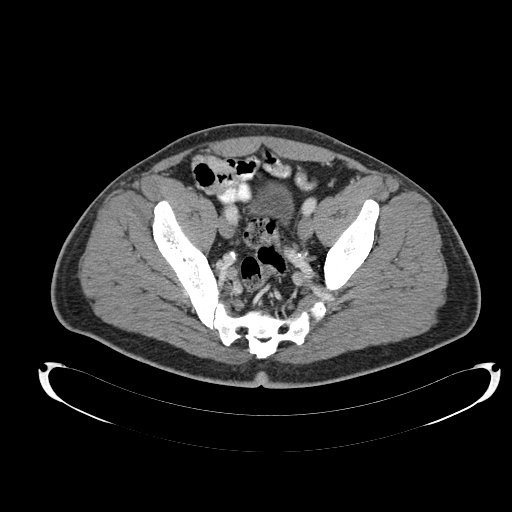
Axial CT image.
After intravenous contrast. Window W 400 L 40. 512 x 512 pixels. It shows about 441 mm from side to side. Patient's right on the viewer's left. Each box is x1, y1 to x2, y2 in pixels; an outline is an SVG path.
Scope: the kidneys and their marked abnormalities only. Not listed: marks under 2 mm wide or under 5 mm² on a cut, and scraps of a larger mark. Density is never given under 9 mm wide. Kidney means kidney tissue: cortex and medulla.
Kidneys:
No kidney is on this slice, which lies about 12 cm below the level of the kidneys.